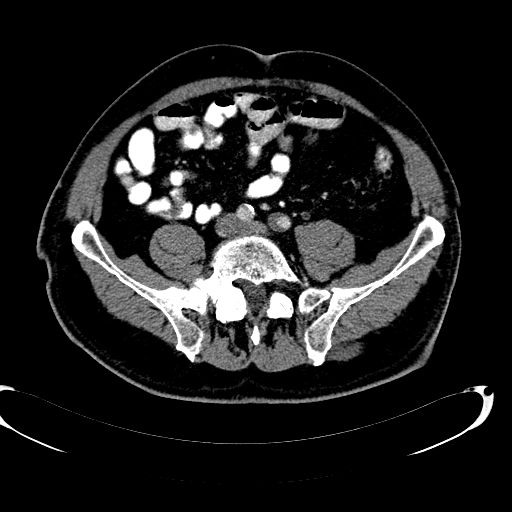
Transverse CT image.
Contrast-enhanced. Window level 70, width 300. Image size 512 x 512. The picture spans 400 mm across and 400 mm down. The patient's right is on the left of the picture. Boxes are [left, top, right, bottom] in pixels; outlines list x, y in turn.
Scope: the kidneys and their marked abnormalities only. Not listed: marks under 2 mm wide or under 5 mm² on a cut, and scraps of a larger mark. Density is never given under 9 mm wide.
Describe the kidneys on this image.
No kidney is on this slice, which lies about 5 cm below the level of the kidney.